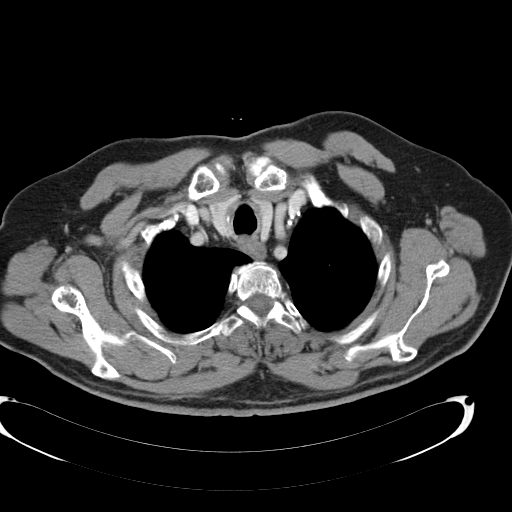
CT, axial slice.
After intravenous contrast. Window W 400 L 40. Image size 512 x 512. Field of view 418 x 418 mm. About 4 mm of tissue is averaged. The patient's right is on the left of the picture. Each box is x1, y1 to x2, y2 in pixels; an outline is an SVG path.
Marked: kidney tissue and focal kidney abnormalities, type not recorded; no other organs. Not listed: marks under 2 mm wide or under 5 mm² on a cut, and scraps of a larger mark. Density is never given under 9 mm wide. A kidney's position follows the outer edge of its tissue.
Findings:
The slice lies above the level of the kidneys, by roughly 24 cm; no kidney tissue is cut.